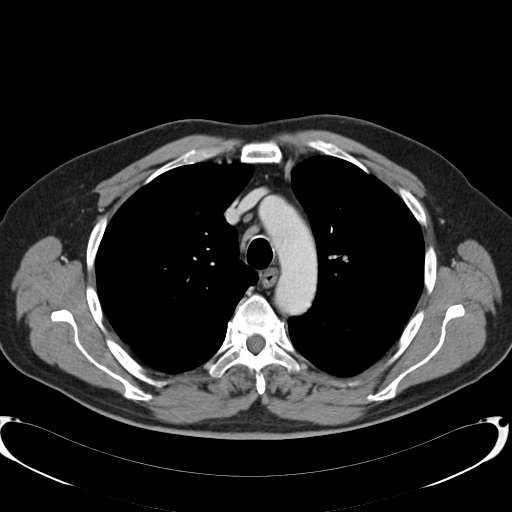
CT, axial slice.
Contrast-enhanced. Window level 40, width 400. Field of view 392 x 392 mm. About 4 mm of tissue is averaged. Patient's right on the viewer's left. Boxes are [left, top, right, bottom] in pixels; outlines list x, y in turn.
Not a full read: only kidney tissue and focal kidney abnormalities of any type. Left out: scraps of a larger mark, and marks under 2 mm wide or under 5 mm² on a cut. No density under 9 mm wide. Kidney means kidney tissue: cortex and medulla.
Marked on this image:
The slice lies above the level of the kidneys, by about 20 cm; no kidney tissue is cut.